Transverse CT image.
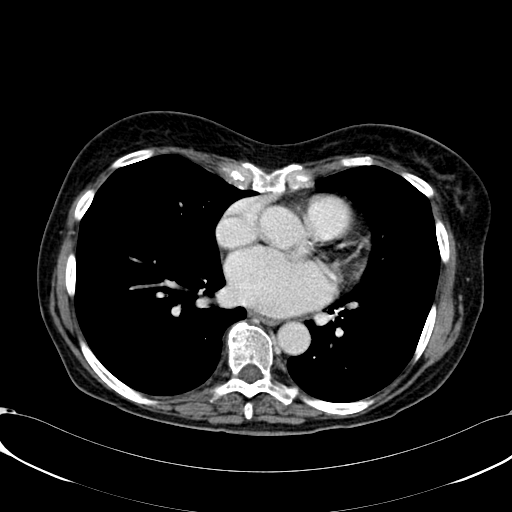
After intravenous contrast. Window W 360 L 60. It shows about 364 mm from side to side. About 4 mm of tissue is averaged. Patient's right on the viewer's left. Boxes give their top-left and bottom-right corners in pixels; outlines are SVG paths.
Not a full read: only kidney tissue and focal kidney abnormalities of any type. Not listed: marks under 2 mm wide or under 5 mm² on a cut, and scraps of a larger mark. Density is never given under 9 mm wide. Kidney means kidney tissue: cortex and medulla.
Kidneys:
The slice lies above the level of the kidneys, by about 13 cm; no kidney tissue is cut.